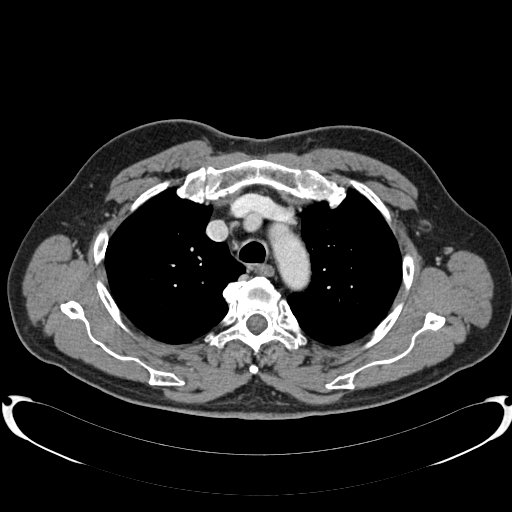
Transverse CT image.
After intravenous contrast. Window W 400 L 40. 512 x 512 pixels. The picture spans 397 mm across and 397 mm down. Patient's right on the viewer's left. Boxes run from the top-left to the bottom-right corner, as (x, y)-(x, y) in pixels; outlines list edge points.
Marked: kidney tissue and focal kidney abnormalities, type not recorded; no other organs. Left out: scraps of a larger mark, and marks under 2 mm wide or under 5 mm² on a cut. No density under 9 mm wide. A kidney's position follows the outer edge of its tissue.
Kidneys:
This slice is roughly 22 cm above the level of the kidneys and shows no kidney.